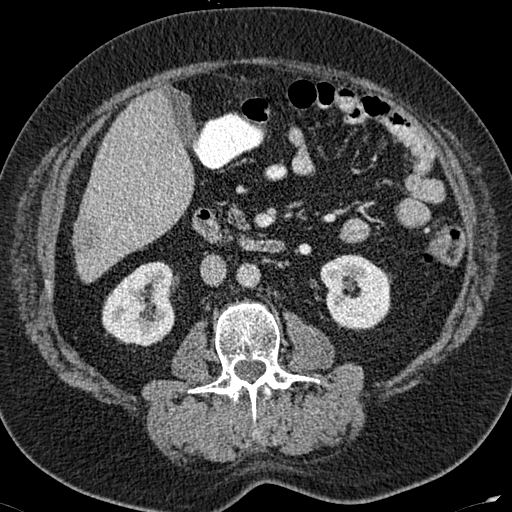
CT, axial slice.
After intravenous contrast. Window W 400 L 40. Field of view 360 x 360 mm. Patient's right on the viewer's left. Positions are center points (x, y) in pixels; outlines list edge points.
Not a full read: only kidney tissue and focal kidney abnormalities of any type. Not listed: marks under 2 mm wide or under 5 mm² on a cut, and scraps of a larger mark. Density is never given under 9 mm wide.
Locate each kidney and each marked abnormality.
Right kidney tissue: outline (157, 262) (164, 263) (171, 269) (172, 272) (172, 284) (171, 289) (169, 290) (168, 296) (169, 301) (171, 302) (172, 309) (174, 310) (174, 321) (172, 322) (171, 329) (161, 340) (157, 341) (156, 343) (150, 344) (149, 346) (141, 346) (140, 344) (134, 343) (125, 343) (120, 338) (115, 337) (113, 334) (110, 333) (104, 326) (104, 321) (102, 320) (102, 316) (104, 315) (105, 303) (107, 302) (110, 294) (117, 288) (118, 284) (125, 277) (133, 273) (141, 266) (147, 265) (148, 263). Left kidney tissue: outline (345, 255) (357, 255) (363, 257) (364, 259) (373, 263) (376, 267) (378, 267) (387, 276) (388, 279) (388, 285) (390, 286) (390, 307) (388, 308) (387, 314) (383, 319) (379, 321) (375, 326) (369, 327) (368, 329) (353, 329) (352, 327) (341, 326) (333, 319) (329, 307) (327, 306) (327, 293) (329, 292) (329, 291) (327, 290) (326, 285) (321, 279) (321, 269) (326, 263) (330, 262) (331, 260).
No focal abnormality is marked in either kidney on this image.